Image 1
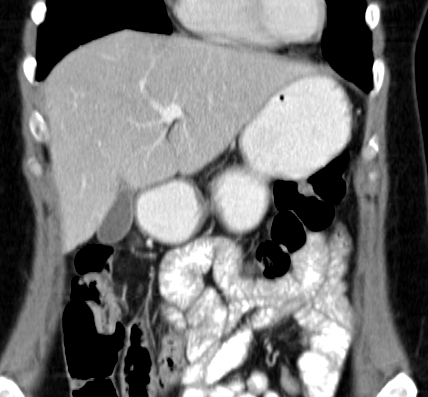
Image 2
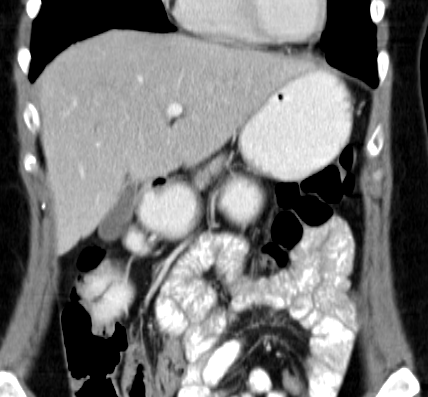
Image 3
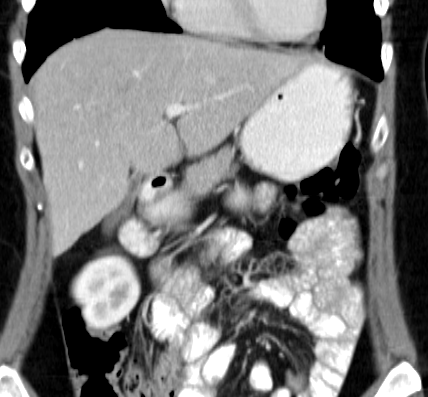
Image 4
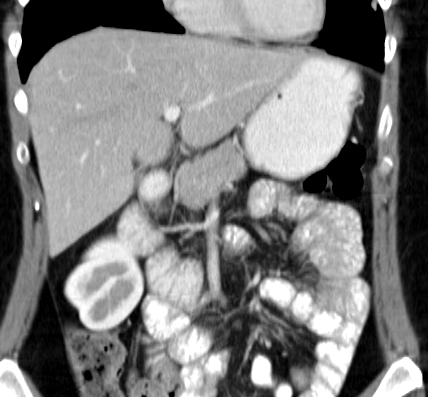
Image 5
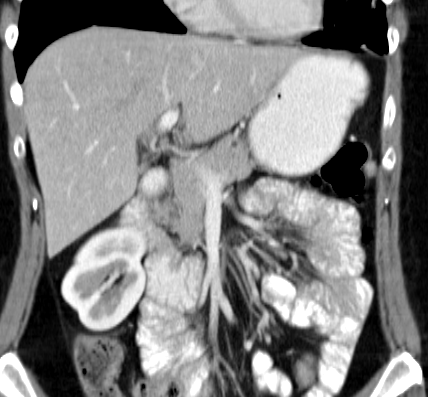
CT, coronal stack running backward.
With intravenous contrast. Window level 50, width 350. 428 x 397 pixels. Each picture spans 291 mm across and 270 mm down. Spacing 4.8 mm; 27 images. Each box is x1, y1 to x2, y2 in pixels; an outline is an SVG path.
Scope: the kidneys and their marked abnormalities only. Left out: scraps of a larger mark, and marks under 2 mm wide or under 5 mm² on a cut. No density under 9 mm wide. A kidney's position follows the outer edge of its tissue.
Right kidney: first seen on image 2. On image 4, right kidney x1=63 y1=234 x2=146 y2=333. Images 1 to 5: no focal lesion recorded.
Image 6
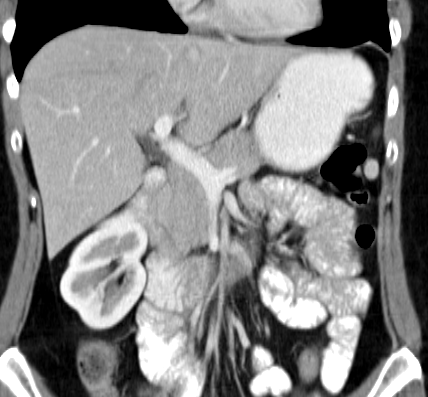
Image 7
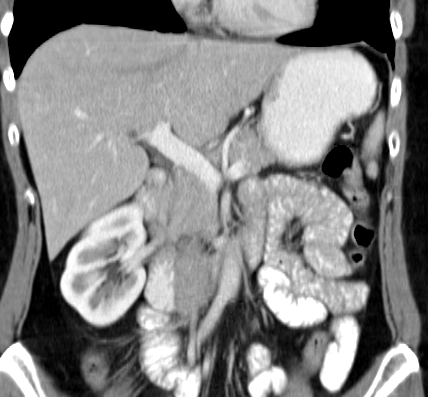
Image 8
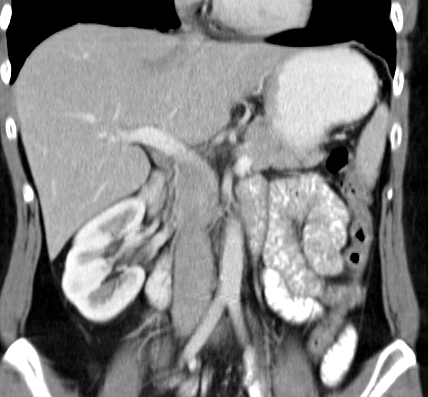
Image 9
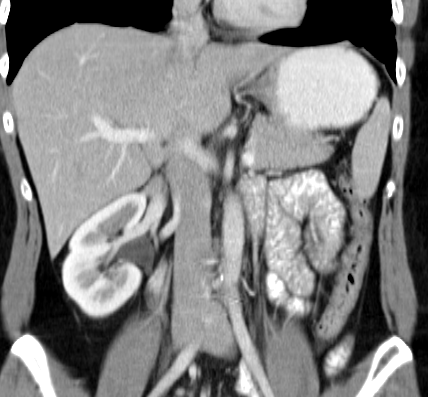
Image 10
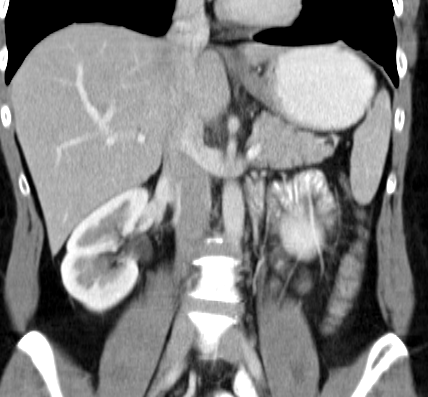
The left kidney comes into view on image 10. On image 10, right kidney x1=59 y1=187 x2=151 y2=312 and left kidney x1=282 y1=214 x2=325 y2=260. No focal lesion is marked on images 6 to 10.
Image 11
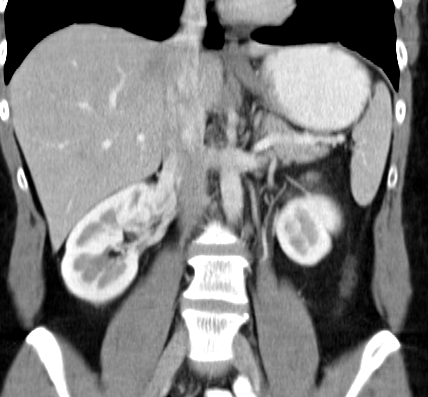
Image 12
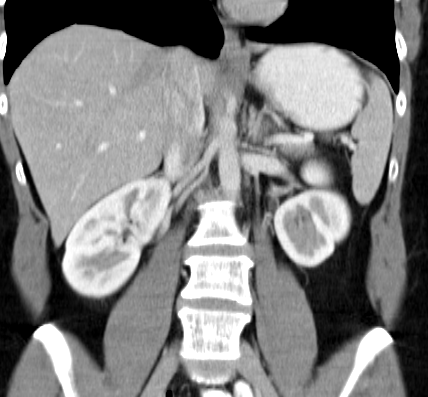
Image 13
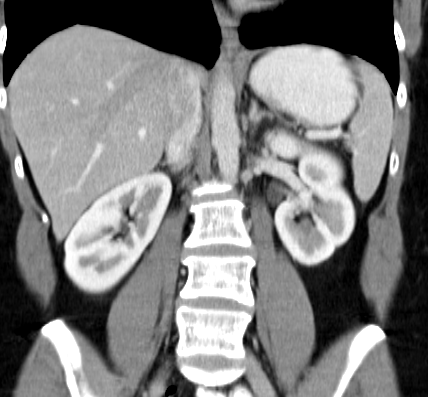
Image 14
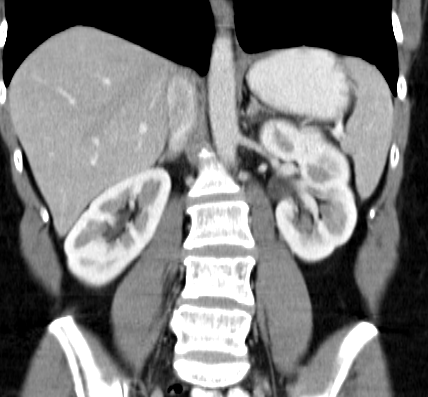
Image 12: right kidney x1=61 y1=177 x2=173 y2=300. Images 11 to 14: no focal lesion recorded.
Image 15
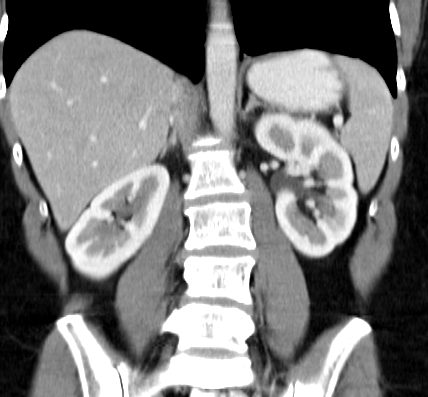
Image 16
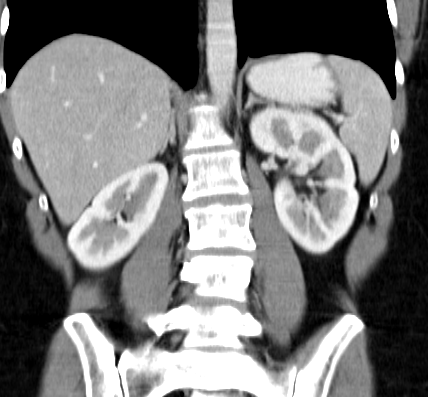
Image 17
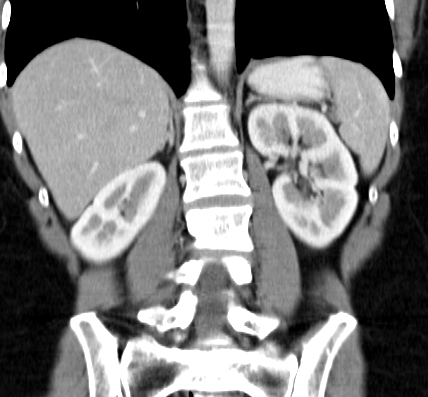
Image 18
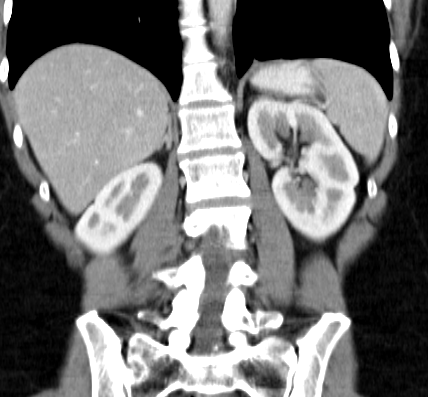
On image 18, right kidney x1=73 y1=159 x2=164 y2=255 and left kidney x1=246 y1=97 x2=361 y2=242. No focal lesion is marked on images 15 to 18.
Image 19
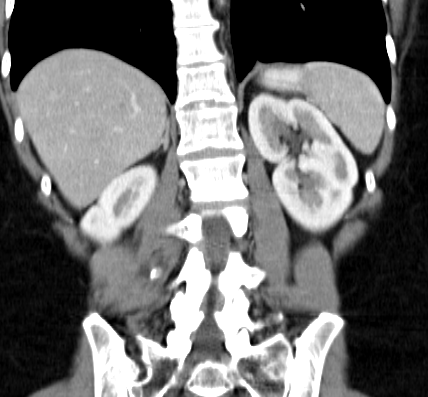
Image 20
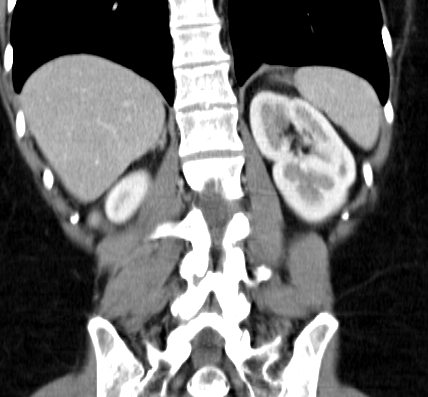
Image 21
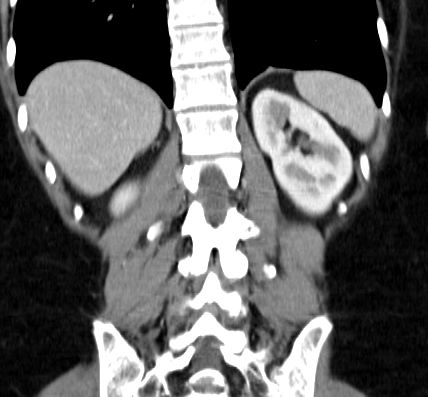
On image 19, right kidney x1=78 y1=163 x2=158 y2=244 and left kidney x1=246 y1=92 x2=360 y2=233. No focal lesion is marked on images 19 to 21. The right kidney ends on image 21.
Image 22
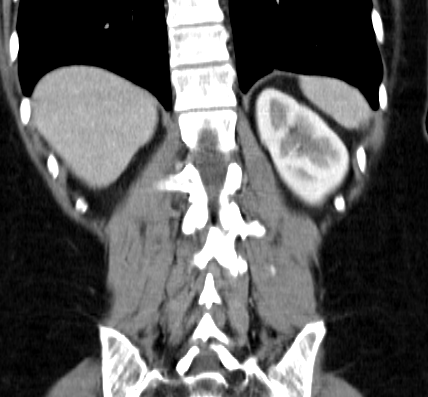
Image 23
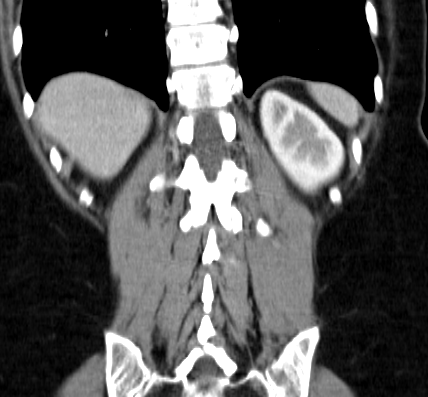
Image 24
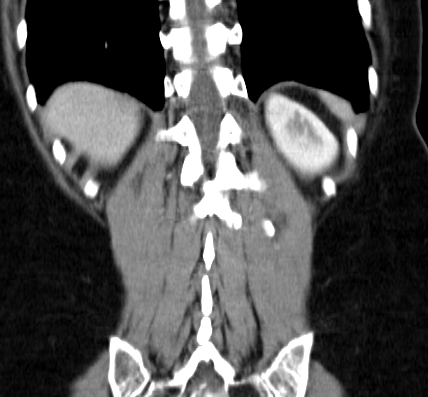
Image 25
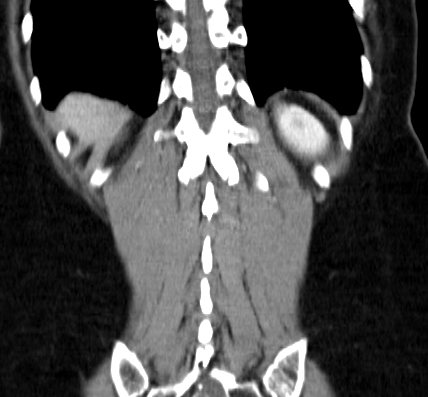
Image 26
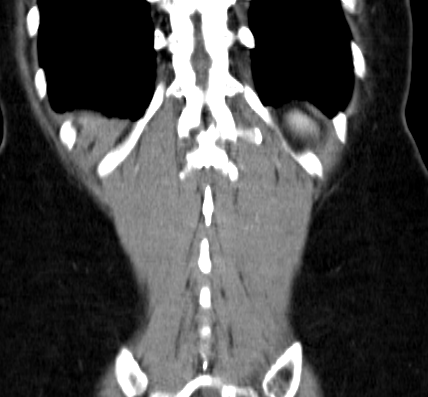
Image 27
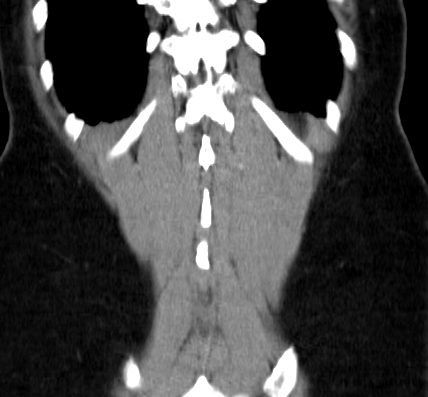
On image 22, left kidney x1=254 y1=86 x2=351 y2=206. Images 22 to 27: no focal lesion recorded. Left kidney: last seen on image 26.
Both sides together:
Right kidney: about 14 cm long, about 230 mL of kidney tissue, no marked focal lesions.
The left kidney measures about 13.5 cm from pole to pole (tissue volume about 220 mL), with no marked focal lesions.